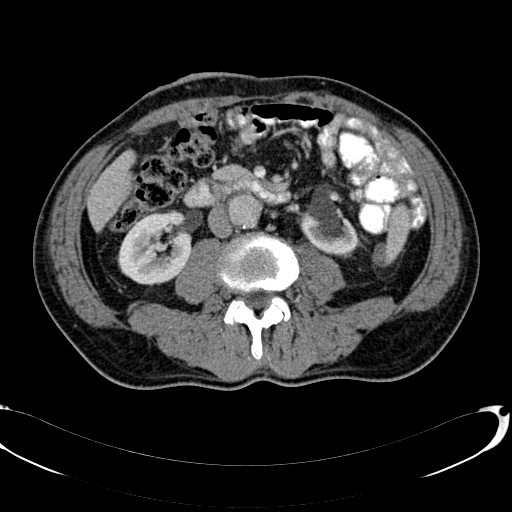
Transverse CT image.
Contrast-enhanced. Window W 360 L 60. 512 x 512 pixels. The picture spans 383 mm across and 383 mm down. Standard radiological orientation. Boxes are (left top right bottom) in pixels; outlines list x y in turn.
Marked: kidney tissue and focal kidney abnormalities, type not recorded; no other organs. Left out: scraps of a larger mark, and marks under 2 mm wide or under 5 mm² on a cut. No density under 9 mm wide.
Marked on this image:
Right kidney tissue: outline (171 213 183 215 184 223 183 225 179 226 175 225 172 227 172 229 165 230 158 236 158 238 156 239 160 243 162 243 164 250 157 253 156 256 162 257 163 255 169 254 172 249 172 239 179 233 186 233 190 237 191 241 190 255 188 256 186 265 174 278 169 279 168 281 155 283 154 285 143 285 142 283 134 281 133 279 131 279 123 273 119 265 120 247 123 244 124 238 130 232 135 223 141 221 148 215). Left kidney tissue: outline (305 213 313 214 322 225 319 225 323 226 325 230 334 238 336 237 341 231 340 218 343 217 346 219 356 231 357 244 355 248 350 253 344 255 331 255 324 253 318 249 307 238 301 227 301 219).
No focal abnormality is marked in either kidney on this image.